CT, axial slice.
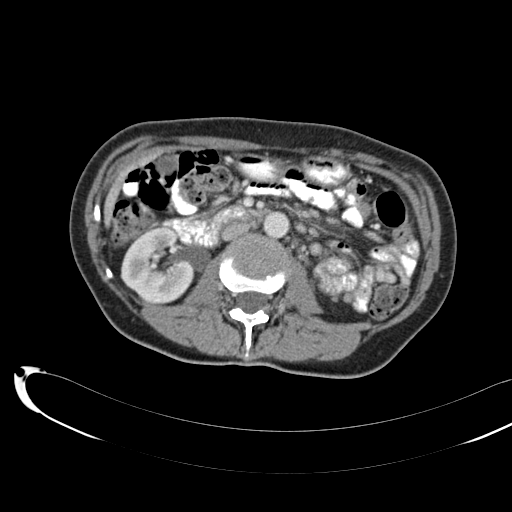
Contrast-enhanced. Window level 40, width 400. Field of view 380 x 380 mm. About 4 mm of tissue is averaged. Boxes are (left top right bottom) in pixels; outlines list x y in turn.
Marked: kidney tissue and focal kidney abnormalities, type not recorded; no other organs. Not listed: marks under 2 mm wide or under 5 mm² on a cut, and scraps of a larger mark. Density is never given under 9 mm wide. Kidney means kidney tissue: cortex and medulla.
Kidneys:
Right kidney tissue: (119 226 195 305); the slice crosses its middle third. This cut lies at the very end of the left kidney.
No focal abnormality is marked in the right kidney on this image.